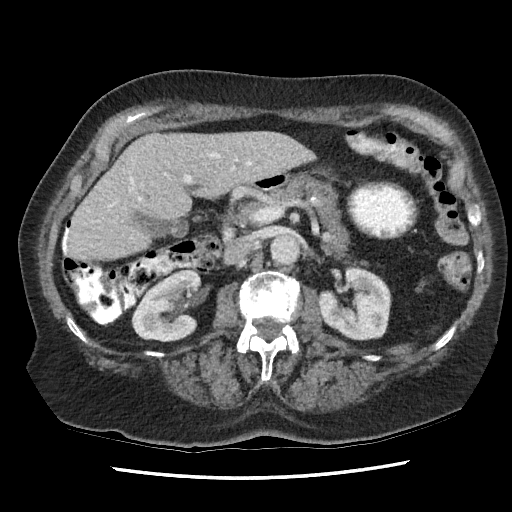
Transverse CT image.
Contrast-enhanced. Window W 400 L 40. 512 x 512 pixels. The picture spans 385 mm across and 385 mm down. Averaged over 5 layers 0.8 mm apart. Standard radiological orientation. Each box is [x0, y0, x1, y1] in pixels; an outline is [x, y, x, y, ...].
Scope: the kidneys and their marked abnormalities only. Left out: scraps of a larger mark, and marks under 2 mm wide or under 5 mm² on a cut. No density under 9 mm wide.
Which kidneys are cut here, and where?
Right kidney [130, 269, 203, 344]; the slice crosses its interpolar region. Left kidney [318, 266, 393, 342]; the slice crosses its interpolar region.
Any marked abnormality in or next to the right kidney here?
No. No focal abnormality is marked in the right kidney on this image.
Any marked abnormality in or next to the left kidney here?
No. No focal abnormality is marked in the left kidney on this image.